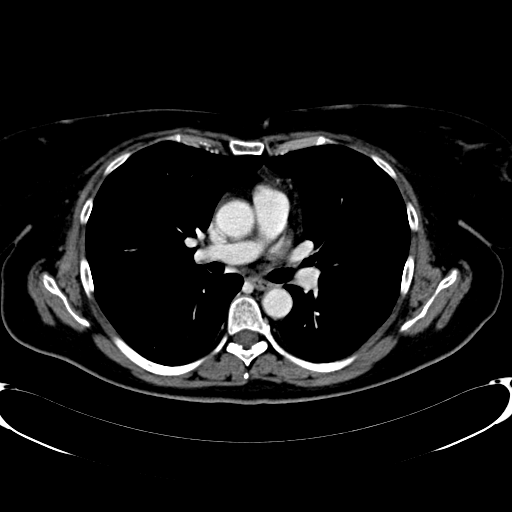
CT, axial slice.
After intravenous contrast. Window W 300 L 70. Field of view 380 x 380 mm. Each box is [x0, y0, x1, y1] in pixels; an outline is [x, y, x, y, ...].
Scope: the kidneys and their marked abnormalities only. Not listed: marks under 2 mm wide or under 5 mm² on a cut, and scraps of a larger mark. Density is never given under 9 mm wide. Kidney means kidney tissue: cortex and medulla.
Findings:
No kidney is on this slice, which lies about 15 cm above the level of the kidney.